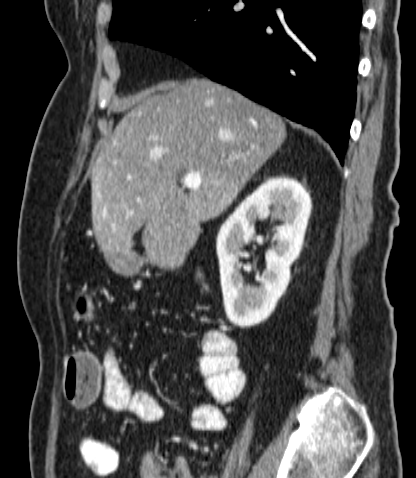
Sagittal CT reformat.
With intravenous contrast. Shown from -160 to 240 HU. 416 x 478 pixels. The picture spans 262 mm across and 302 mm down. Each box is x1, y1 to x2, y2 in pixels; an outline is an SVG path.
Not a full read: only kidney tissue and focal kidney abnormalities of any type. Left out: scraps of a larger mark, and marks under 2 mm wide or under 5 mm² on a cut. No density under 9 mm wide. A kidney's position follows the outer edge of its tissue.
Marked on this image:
Right kidney tissue: outline M277 176H287L301 184L304 191L307 193L309 197L311 212L305 225V233L301 244L300 252L297 259L289 267L287 285L281 297L278 299L279 300L275 309L269 316L255 326H251L249 328H241L233 323L227 316L224 307L221 292L220 265L217 257L218 233L229 216L245 200L250 197L263 183H266Z.
No focal abnormality is marked in the right kidney on this image.